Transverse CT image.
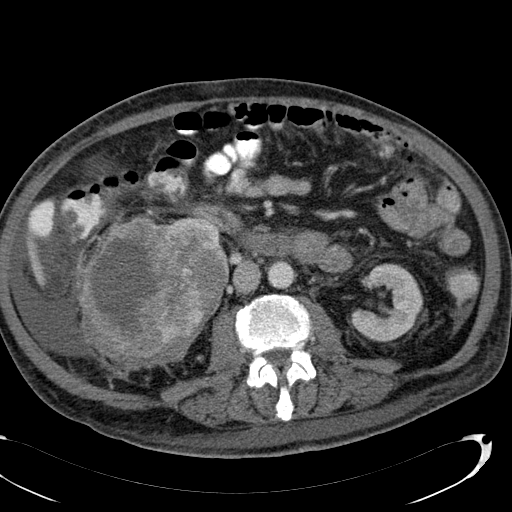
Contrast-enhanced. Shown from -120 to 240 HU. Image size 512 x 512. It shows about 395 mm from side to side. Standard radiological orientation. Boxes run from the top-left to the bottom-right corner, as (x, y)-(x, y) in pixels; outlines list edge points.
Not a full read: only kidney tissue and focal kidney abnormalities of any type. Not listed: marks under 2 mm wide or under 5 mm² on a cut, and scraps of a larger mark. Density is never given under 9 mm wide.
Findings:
Right kidney tissue: outline (196, 218) (205, 219) (217, 227) (220, 236) (220, 244) (225, 254) (227, 255) (229, 263) (229, 273) (226, 272) (225, 269) (225, 263) (223, 255) (216, 244) (213, 235) (209, 230) (206, 229). Left kidney tissue: (349, 262)-(425, 344).
130 mm lesion of the right kidney, outline (141, 219) (159, 226) (174, 226) (187, 220) (197, 220) (201, 222) (207, 229) (211, 231) (216, 243) (223, 254) (225, 268) (227, 272) (227, 285) (218, 308) (212, 316) (212, 318) (205, 323) (200, 333) (194, 340) (185, 357) (182, 360) (179, 362) (172, 362) (125, 372) (116, 368) (109, 361) (101, 357) (82, 338) (80, 332) (82, 311) (78, 297) (77, 273) (80, 268) (86, 268) (88, 266) (91, 256) (96, 251) (98, 242) (103, 233) (108, 229) (123, 223) (128, 223); average density 50 HU.
No focal abnormality is marked in the left kidney on this image.